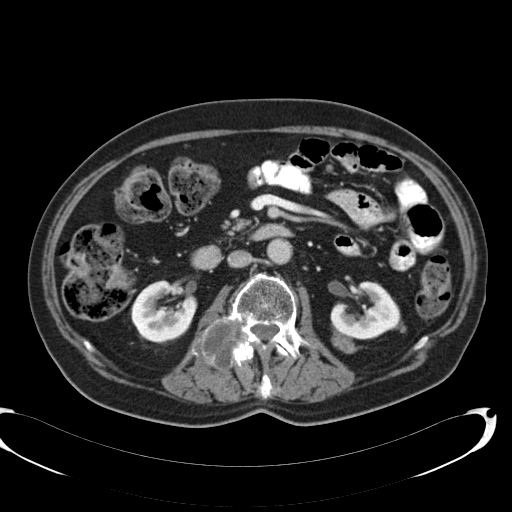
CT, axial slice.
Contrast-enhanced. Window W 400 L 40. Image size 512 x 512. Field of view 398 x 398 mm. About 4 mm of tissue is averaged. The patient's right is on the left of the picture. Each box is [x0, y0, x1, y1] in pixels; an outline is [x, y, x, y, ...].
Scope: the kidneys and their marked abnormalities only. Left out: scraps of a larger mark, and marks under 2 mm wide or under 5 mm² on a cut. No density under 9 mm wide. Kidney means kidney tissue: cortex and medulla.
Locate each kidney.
Right kidney tissue: [130, 279, 199, 344], cut through its interpolar region. Left kidney tissue: outline [363, 282, 375, 283, 384, 289, 397, 304, 400, 313, 400, 319, 393, 328, 382, 335, 369, 340, 354, 339, 342, 333, 334, 326, 331, 319, 332, 309, 339, 302, 346, 306, 347, 312, 352, 316, 363, 316, 366, 313, 367, 309, 374, 304, 374, 302, 368, 295, 359, 288, 360, 284].
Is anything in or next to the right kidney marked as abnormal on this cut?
No. No focal abnormality is marked in the right kidney on this image.
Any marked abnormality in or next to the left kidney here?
Yes. The left kidney has a lesion of 26 mm, posteromedial part, outline [332, 326, 335, 326, 343, 335, 350, 338, 353, 341, 353, 343, 356, 347, 356, 350, 354, 352, 348, 354, 342, 351, 333, 344, 334, 333, 332, 330]; mean about 55 HU, darker than the nearby kidney tissue (about 185 HU). The left kidney has a lesion of 9 mm, lateral part, at [394, 320, 407, 334].